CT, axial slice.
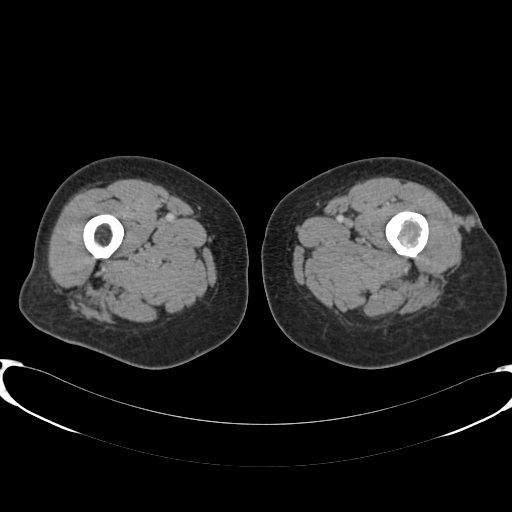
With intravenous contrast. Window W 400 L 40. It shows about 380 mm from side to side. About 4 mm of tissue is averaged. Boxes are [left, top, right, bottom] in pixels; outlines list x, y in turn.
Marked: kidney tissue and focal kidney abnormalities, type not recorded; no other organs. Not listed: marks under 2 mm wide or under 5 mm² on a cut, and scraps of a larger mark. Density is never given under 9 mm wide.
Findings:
No kidney is on this slice, which lies roughly 27 cm below the level of the kidneys.